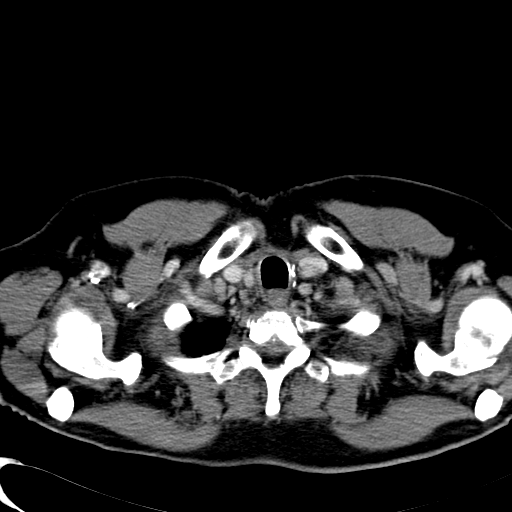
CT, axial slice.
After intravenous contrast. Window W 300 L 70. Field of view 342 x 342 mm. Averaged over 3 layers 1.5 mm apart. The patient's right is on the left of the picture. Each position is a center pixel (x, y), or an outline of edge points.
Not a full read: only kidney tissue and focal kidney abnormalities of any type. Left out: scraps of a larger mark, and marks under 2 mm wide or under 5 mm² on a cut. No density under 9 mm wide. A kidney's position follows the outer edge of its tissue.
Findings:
This slice is about 27 cm above the level of the kidneys and shows no kidney.